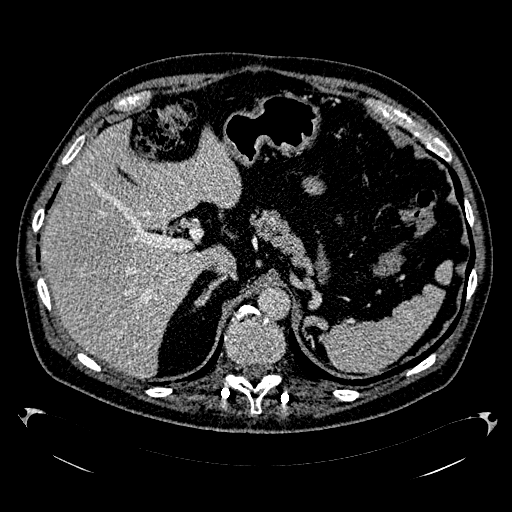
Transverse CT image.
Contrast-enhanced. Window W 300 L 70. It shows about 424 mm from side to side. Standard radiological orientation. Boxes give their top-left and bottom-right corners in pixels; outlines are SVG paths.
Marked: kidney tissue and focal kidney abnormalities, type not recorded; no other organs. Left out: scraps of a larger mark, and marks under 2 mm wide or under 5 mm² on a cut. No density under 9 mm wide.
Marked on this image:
No kidney is on this slice, which lies less than 3 cm above the level of the kidney.